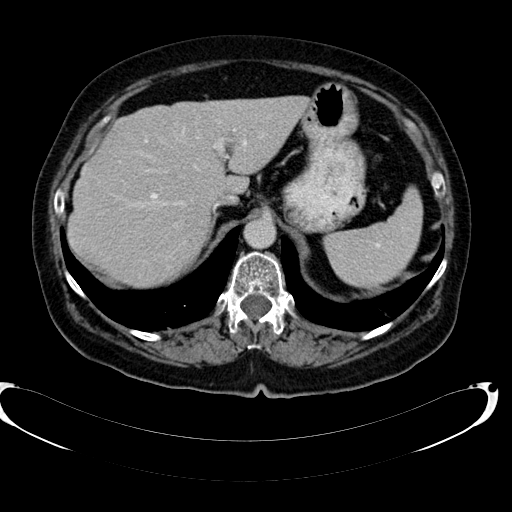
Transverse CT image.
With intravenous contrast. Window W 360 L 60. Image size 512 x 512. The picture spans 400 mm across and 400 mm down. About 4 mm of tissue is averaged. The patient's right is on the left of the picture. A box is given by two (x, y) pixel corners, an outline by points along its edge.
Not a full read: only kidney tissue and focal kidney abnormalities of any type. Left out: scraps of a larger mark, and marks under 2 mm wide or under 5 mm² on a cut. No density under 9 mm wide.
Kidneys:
This slice is less than 3 cm above the level of the kidneys and shows no kidney.